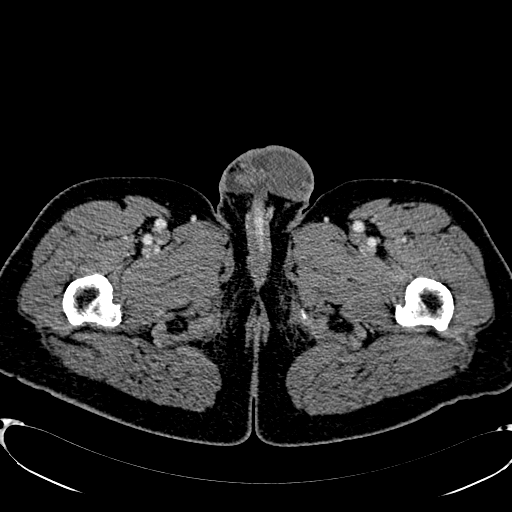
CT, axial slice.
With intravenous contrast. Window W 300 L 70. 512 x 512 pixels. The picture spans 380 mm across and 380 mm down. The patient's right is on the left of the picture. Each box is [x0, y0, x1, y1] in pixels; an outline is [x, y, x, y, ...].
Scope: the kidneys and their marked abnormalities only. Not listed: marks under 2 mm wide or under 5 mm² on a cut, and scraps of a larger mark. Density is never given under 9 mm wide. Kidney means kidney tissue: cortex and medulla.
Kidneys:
The slice lies below the level of the kidney, by roughly 26 cm; no kidney tissue is cut.